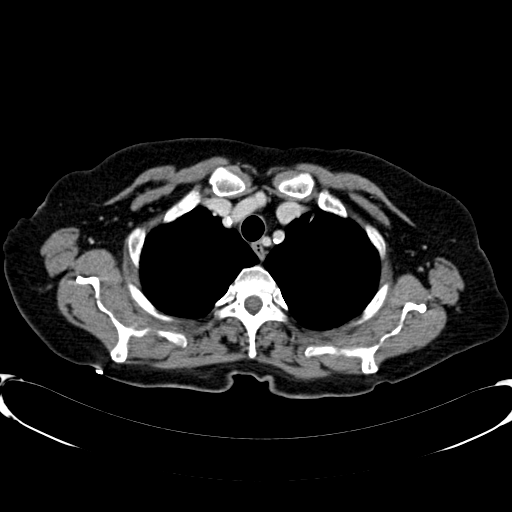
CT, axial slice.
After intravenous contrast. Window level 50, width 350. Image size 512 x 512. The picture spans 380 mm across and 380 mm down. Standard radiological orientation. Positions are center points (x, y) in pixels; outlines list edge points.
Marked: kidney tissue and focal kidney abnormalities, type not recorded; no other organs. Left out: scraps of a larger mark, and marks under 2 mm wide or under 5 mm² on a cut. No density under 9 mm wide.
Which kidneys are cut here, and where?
The slice lies above the level of the kidney, by roughly 27 cm; no kidney tissue is cut.
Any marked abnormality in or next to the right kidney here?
No.
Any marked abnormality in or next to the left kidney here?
No.